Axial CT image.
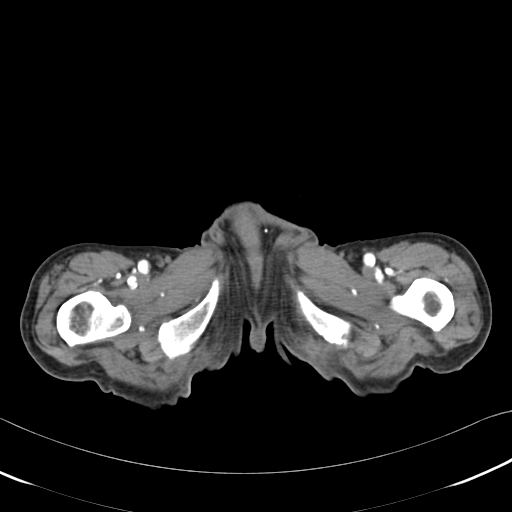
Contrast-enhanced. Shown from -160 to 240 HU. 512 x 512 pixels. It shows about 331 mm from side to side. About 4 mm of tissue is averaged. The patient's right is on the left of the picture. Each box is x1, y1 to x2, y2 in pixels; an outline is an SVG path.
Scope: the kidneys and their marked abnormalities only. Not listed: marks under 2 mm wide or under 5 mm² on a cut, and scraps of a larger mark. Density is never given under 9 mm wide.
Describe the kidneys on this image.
This slice is roughly 26 cm below the level of the kidneys and shows no kidney.